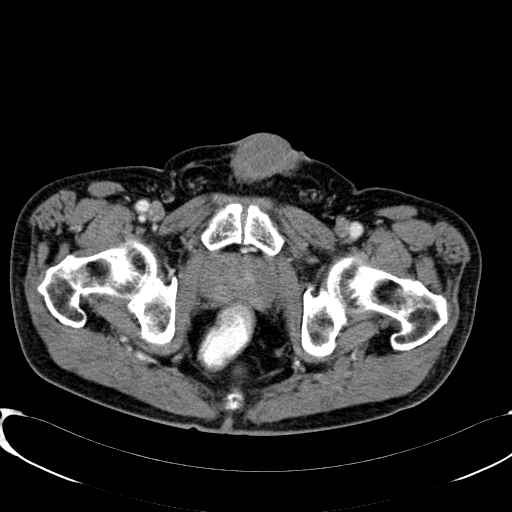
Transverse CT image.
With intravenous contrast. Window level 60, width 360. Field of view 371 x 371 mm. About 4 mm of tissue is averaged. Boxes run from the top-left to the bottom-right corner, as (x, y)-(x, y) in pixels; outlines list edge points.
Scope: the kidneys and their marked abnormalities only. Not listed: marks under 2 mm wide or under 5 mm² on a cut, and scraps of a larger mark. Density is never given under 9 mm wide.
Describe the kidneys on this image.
No kidney is on this slice, which lies about 20 cm below the level of the kidneys.